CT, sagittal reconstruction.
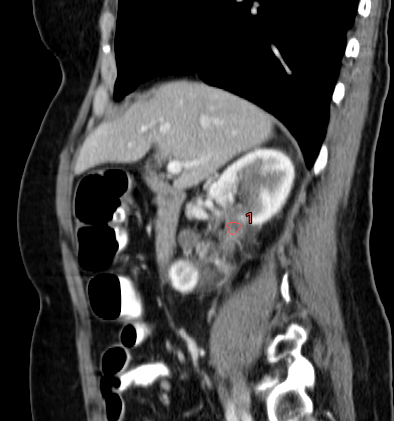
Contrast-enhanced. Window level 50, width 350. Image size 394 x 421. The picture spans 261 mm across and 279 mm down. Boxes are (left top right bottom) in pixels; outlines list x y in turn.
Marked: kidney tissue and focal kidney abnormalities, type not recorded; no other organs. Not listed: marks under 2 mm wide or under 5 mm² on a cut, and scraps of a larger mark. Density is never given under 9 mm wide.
Right kidney tissue: in three parts, outline (185 258 192 258 194 260 197 264 197 271 198 272 197 283 193 289 188 293 174 289 173 282 170 276 171 267 180 259), outline (186 229 194 229 196 231 196 242 191 248 186 248 181 246 179 242 179 232) and outline (258 149 278 149 284 152 289 157 295 169 293 184 286 202 278 212 262 226 254 240 242 240 236 243 232 248 225 249 222 245 222 234 228 226 233 227 231 230 233 233 234 233 237 230 236 227 240 226 233 224 235 220 235 215 237 214 231 209 214 201 208 193 208 189 211 184 214 183 220 177 226 168 240 157).
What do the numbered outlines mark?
1. The right kidney has an abnormality of 8 mm, mid portion.
Marked but not outlined on the picture:
Abnormality of the right kidney, anterior mid portion, 7 mm, at (227 212 238 223).